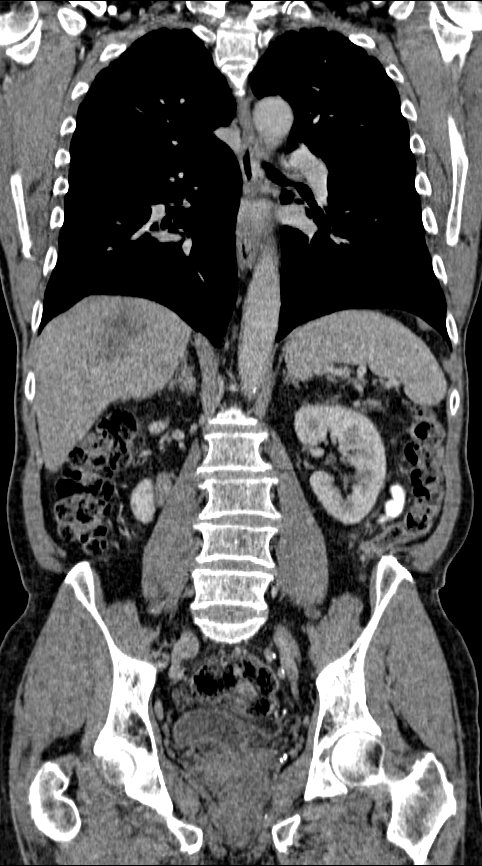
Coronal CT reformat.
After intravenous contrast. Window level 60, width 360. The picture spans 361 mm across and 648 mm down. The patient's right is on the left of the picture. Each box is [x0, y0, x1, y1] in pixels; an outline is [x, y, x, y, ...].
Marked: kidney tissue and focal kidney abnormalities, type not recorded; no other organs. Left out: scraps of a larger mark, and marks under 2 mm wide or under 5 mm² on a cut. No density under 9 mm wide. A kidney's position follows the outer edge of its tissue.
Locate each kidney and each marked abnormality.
The right kidney is not seen on this cut. Left kidney tissue: [293, 403, 388, 527].
No focal lesion is recorded in the left kidney on this cut.